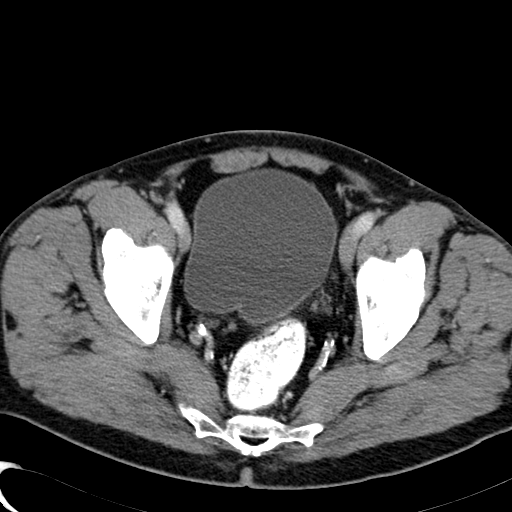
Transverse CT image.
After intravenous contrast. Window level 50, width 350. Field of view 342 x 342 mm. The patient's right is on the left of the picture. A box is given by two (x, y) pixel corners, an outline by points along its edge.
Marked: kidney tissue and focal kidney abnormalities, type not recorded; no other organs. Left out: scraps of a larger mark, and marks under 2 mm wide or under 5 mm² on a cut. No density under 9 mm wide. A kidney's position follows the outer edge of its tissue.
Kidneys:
The slice lies below the level of the kidneys, by roughly 12 cm; no kidney tissue is cut.